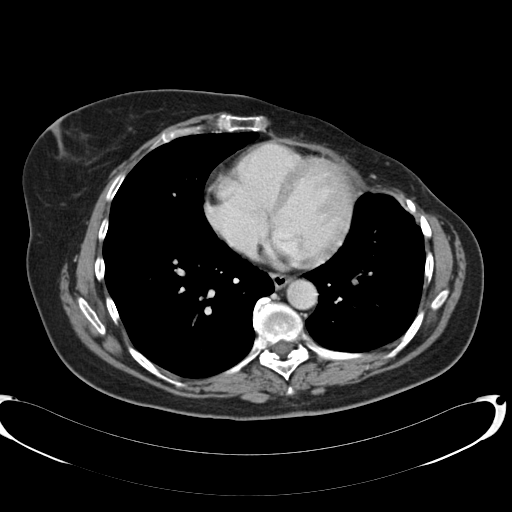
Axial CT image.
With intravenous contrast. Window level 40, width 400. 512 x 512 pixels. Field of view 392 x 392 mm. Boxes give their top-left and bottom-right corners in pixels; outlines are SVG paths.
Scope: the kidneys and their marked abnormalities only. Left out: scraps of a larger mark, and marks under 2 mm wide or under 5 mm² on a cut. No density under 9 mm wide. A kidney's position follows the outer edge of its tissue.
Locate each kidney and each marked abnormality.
No kidney is on this slice, which lies about 9 cm above the level of the kidneys.